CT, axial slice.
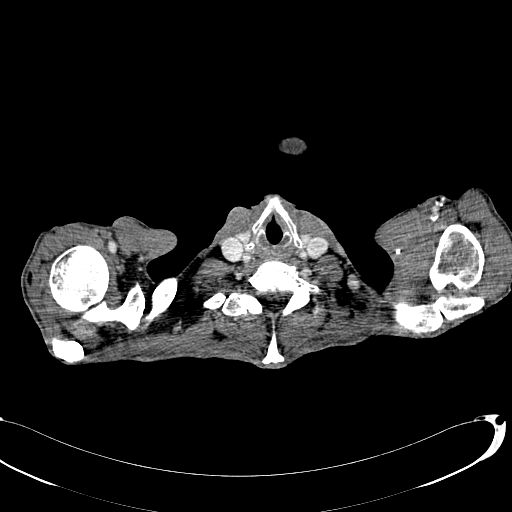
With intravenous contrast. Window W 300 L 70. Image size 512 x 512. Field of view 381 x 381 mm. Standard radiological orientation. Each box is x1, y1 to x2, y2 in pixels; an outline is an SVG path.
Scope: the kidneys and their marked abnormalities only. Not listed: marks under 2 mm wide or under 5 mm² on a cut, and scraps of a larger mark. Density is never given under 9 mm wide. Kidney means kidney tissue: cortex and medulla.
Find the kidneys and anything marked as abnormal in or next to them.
No kidney is on this slice, which lies roughly 34 cm above the level of the kidney.